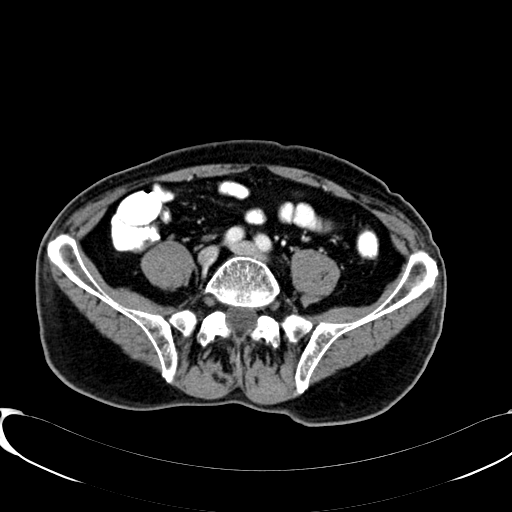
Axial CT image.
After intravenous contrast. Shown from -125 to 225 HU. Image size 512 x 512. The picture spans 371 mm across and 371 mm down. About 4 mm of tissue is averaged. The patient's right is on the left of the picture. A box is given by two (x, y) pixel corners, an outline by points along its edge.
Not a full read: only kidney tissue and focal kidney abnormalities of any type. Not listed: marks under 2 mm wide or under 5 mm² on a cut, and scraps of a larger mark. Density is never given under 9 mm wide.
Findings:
The slice lies below the level of the kidneys, by roughly 7 cm; no kidney tissue is cut.